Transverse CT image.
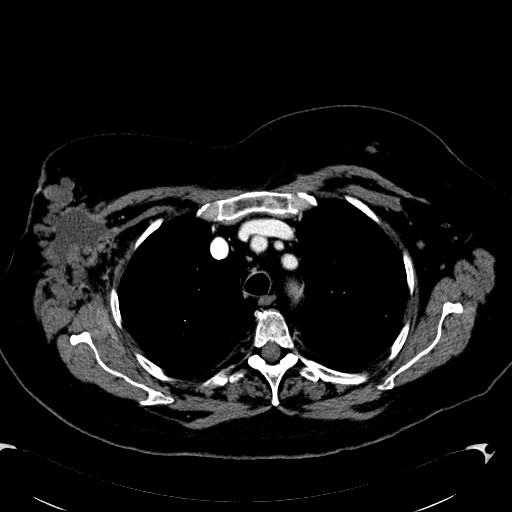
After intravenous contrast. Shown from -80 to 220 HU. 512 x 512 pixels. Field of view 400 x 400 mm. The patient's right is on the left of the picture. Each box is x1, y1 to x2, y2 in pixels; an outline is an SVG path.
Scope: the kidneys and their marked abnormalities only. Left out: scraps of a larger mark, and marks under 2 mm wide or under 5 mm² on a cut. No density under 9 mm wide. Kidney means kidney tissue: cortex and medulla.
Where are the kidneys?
The slice lies above the level of the kidneys, by roughly 19 cm; no kidney tissue is cut.
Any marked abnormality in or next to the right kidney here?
No.
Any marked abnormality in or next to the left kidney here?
No.